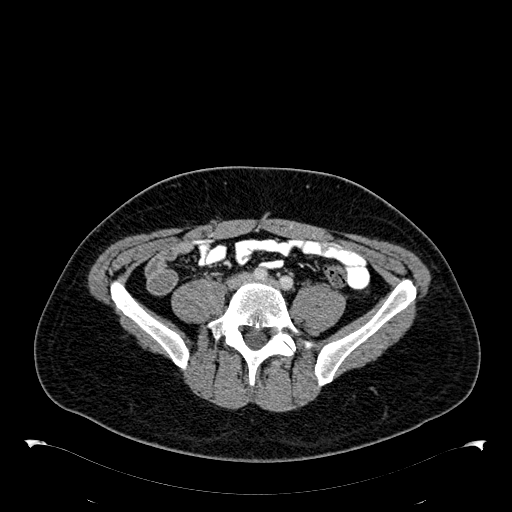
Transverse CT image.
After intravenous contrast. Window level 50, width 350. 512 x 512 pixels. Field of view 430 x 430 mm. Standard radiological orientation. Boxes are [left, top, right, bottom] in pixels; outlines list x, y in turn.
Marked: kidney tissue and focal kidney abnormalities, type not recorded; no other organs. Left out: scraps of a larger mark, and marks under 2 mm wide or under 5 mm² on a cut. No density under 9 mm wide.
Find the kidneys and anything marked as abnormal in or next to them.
The slice lies below the level of the kidneys, by roughly 7 cm; no kidney tissue is cut.